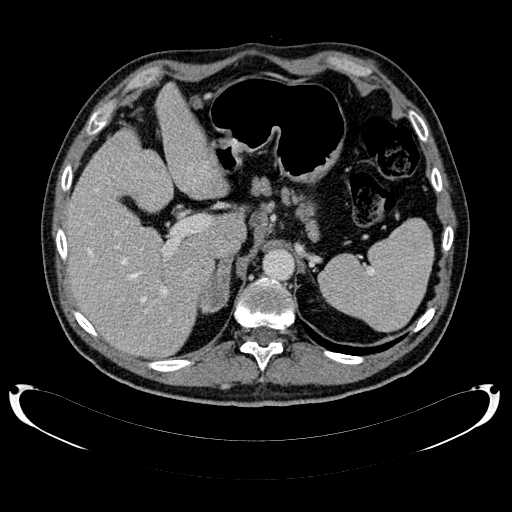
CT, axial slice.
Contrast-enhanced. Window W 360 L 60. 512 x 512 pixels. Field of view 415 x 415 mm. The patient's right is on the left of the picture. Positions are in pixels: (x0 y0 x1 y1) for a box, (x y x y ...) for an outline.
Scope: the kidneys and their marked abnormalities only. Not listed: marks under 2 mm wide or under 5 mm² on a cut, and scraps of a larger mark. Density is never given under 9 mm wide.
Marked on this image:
No kidney is on this slice, which lies less than 3 cm above the level of the kidneys.